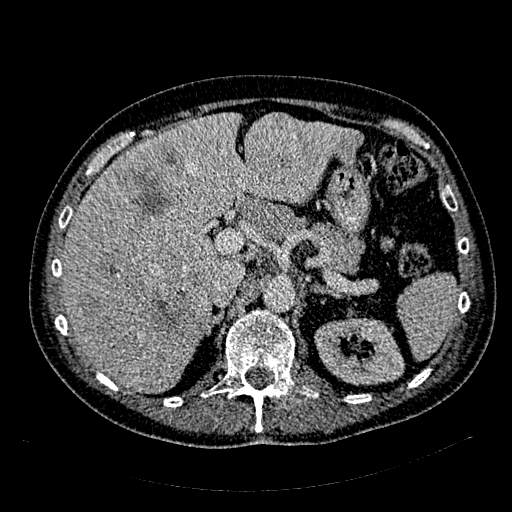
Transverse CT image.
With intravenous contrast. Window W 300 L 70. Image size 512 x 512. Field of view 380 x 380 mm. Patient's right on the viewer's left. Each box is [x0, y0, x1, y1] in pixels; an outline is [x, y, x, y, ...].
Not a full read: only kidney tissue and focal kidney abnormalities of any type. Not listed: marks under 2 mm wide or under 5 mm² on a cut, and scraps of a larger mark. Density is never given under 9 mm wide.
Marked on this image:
No right kidney on this image. Left kidney tissue: [312, 318, 405, 387].
No lesion is recorded in the left kidney on this cut.